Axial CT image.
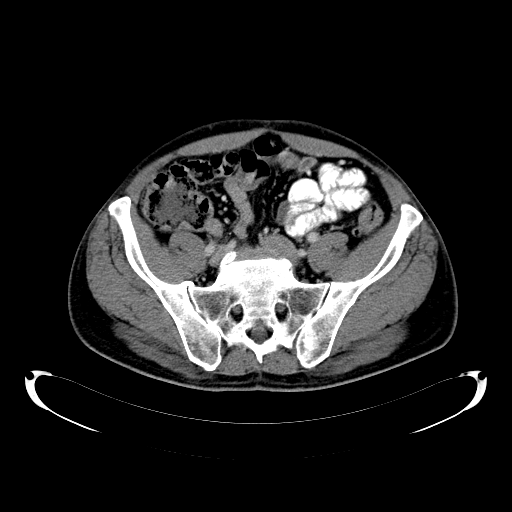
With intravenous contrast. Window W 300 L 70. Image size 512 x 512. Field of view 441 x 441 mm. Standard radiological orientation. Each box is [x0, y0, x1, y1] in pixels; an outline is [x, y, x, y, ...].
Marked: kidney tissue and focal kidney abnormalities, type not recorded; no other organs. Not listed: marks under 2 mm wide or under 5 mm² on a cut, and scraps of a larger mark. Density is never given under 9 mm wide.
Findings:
This slice is about 6 cm below the level of the kidneys and shows no kidney.